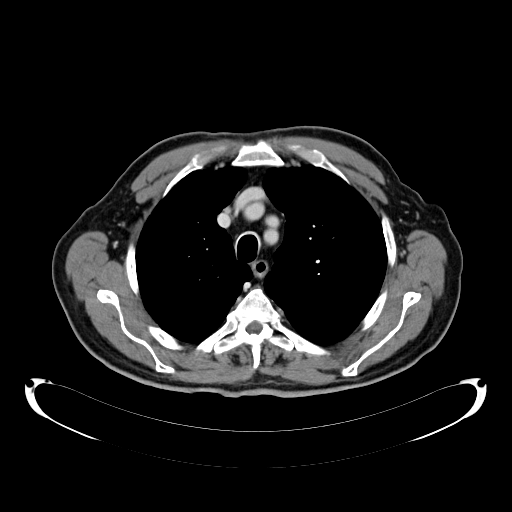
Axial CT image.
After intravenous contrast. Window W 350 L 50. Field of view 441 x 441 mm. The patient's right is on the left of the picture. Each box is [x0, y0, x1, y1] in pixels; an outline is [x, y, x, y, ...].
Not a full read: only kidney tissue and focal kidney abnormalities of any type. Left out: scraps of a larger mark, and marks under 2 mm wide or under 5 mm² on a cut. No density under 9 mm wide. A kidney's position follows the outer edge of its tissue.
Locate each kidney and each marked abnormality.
No kidney is on this slice, which lies roughly 21 cm above the level of the kidneys.